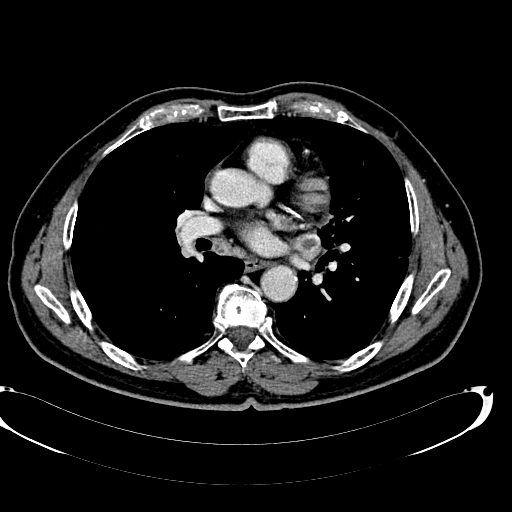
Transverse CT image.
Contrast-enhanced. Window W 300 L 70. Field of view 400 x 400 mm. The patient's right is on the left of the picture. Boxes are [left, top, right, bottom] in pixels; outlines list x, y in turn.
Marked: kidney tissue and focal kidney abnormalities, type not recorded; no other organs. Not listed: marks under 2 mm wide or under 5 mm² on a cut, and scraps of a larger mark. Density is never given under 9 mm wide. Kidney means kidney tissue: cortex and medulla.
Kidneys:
This slice is roughly 15 cm above the level of the kidney and shows no kidney.